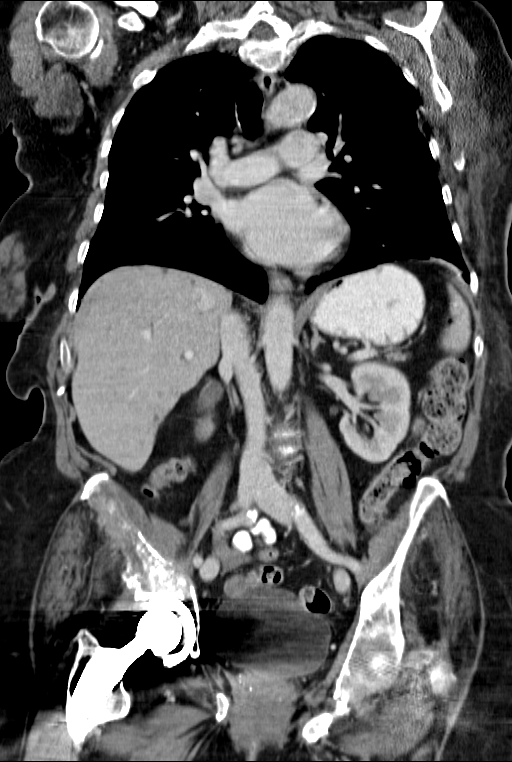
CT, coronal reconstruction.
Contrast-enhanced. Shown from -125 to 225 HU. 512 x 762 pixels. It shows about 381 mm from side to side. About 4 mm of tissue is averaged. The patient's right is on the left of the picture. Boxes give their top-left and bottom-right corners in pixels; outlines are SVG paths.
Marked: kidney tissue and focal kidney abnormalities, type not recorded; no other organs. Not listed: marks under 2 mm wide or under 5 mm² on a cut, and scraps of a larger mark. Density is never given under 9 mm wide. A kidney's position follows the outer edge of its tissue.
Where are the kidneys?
Right kidney x1=196 y1=415 x2=217 y2=439. Left kidney tissue: x1=337 y1=361 x2=412 y2=466.
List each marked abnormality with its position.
No focal lesion is recorded in either kidney on this cut.